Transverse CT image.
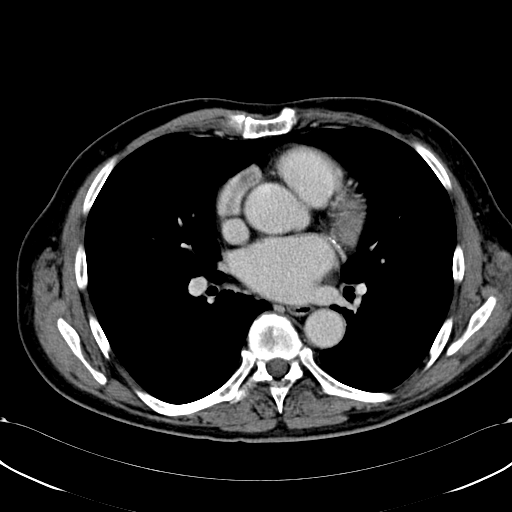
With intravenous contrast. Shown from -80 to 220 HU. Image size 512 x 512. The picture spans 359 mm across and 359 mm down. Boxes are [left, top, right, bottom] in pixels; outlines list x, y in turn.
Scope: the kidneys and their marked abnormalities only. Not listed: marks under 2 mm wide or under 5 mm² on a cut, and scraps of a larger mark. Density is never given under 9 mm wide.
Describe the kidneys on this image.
The slice lies above the level of the kidneys, by about 14 cm; no kidney tissue is cut.